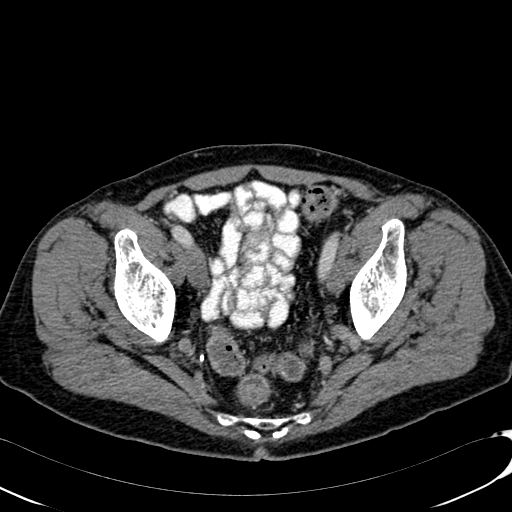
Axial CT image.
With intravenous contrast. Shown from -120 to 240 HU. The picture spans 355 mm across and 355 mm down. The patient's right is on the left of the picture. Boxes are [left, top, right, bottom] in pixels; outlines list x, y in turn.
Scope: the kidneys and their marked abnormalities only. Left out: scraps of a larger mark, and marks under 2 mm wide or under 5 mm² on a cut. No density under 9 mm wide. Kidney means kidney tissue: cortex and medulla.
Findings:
The slice lies below the level of the kidneys, by roughly 12 cm; no kidney tissue is cut.